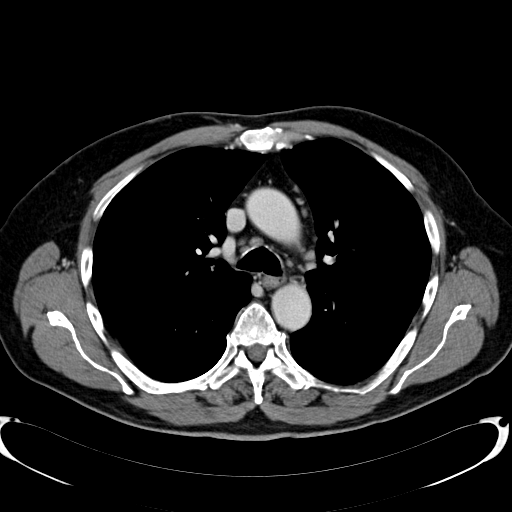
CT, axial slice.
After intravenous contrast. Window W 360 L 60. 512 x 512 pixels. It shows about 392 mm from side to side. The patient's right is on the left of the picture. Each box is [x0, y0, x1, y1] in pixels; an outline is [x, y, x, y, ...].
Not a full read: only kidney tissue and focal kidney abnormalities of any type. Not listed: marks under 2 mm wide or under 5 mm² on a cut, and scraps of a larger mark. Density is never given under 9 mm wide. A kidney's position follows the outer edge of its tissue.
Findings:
No kidney is on this slice, which lies about 18 cm above the level of the kidneys.